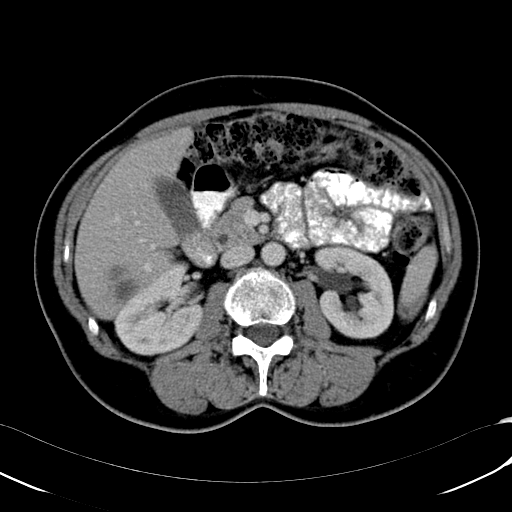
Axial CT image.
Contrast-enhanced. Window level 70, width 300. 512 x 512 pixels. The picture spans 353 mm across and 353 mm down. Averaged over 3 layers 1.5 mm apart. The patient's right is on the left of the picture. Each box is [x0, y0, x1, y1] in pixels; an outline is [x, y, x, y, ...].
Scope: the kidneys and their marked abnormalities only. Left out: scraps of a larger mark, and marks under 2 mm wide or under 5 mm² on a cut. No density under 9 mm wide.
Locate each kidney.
Right kidney tissue: outline [181, 262, 186, 262, 188, 264, 188, 268, 182, 276, 180, 283, 182, 296, 180, 299, 171, 303, 166, 302, 160, 308, 160, 309, 163, 312, 170, 313, 174, 312, 179, 308, 188, 308, 193, 304, 198, 304, 202, 309, 202, 315, 199, 325, 194, 334, 186, 343, 170, 351, 152, 353, 152, 355, 142, 355, 132, 351, 121, 340, 119, 335, 117, 335, 117, 331, 115, 330, 116, 316, 121, 308, 143, 288, 154, 281, 166, 269]; the slice crosses its mid portion. Left kidney tissue: outline [334, 248, 351, 248, 372, 259, 386, 272, 391, 281, 391, 288, 394, 300, 393, 318, 389, 326, 381, 333, 369, 338, 353, 338, 344, 335, 332, 324, 323, 313, 320, 299, 326, 292, 335, 292, 338, 295, 341, 308, 344, 311, 348, 310, 353, 315, 356, 314, 361, 307, 360, 296, 363, 293, 366, 293, 370, 288, 369, 286, 363, 286, 366, 283, 366, 282, 363, 281, 364, 280, 359, 276, 352, 276, 349, 272, 345, 272, 345, 268, 347, 268, 342, 267, 343, 266, 339, 262, 334, 262, 334, 264, 332, 265, 334, 267, 331, 269, 332, 270, 320, 266, 321, 265, 316, 261, 316, 254, 321, 250], at the level of its mid portion.
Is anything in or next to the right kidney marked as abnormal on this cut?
No. The right kidney shows no marked focal lesion here.
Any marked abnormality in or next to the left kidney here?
No. No focal lesion is recorded in the left kidney on this cut.